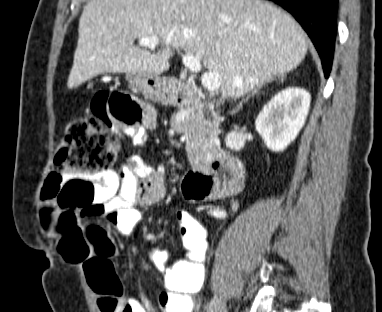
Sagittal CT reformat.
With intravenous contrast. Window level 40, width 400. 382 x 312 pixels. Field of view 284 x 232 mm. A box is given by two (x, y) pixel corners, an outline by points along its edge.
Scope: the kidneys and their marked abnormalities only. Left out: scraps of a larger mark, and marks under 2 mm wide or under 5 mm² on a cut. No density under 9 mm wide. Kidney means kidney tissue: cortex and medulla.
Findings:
Right kidney tissue: outline (288, 87) (299, 87) (301, 89) (308, 91) (309, 109) (305, 116) (303, 126) (295, 139) (283, 151) (271, 151) (266, 147) (264, 141) (258, 134) (256, 129) (256, 119) (266, 103) (273, 99) (275, 95) (277, 95) (280, 91) (283, 91).
No focal abnormality is recorded in the right kidney on this cut.